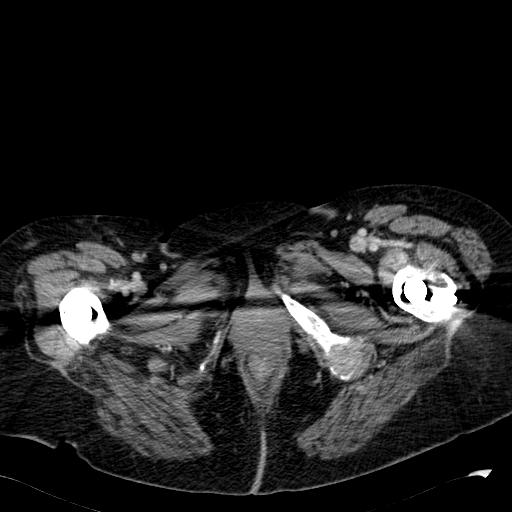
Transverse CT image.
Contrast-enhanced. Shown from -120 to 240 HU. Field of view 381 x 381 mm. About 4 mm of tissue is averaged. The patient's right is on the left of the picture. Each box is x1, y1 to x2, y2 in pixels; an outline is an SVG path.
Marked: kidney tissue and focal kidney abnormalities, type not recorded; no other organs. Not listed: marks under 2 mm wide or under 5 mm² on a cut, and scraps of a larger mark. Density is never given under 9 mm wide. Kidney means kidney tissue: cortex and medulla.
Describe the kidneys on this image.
This slice is about 19 cm below the level of the kidneys and shows no kidney.